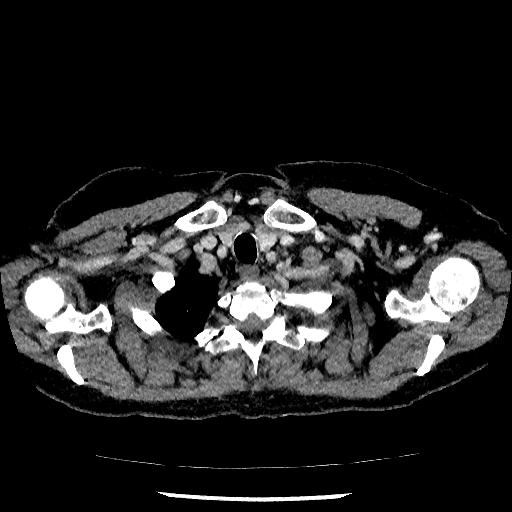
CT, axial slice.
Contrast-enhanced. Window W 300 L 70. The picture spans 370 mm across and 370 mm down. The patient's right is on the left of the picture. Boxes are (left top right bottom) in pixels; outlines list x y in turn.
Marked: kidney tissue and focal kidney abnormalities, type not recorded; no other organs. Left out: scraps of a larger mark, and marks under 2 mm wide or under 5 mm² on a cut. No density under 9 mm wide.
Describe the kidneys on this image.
This slice is roughly 26 cm above the level of the kidneys and shows no kidney.